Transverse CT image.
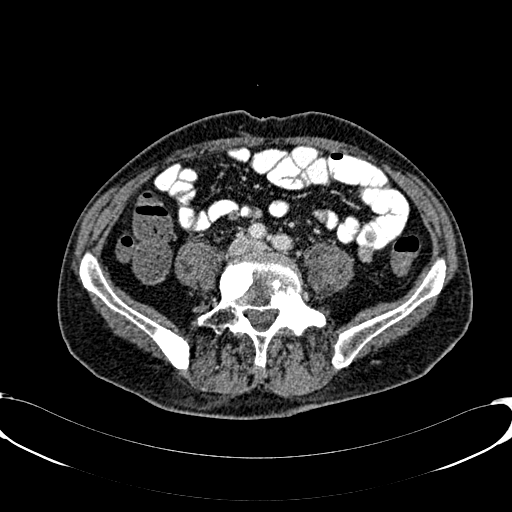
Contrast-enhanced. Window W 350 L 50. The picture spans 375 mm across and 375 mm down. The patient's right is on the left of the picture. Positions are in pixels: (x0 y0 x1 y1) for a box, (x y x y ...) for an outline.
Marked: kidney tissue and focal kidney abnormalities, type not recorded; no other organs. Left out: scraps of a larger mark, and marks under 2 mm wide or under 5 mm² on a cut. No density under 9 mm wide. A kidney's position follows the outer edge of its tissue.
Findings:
No kidney is on this slice, which lies roughly 4 cm below the level of the kidneys.